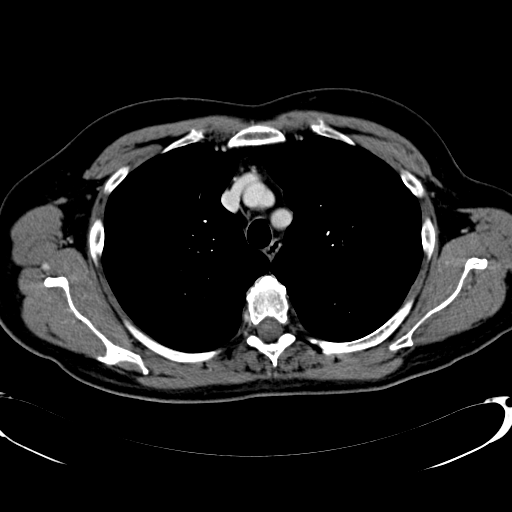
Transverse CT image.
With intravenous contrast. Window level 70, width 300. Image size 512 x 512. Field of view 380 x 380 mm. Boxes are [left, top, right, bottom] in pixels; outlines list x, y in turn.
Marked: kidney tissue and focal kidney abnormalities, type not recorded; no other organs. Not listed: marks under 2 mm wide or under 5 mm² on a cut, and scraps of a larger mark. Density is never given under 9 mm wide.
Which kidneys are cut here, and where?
No kidney is on this slice, which lies about 18 cm above the level of the kidneys.
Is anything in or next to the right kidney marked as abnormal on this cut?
No.
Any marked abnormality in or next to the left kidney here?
No.